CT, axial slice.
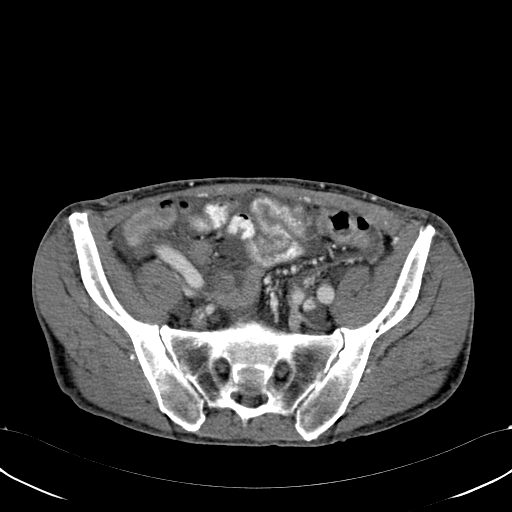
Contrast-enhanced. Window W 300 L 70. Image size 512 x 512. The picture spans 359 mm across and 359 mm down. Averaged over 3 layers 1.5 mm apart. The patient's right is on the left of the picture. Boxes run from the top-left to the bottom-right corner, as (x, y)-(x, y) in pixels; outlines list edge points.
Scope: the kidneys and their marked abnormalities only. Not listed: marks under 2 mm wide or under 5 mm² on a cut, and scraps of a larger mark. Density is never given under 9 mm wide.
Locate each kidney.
The slice lies below the level of the kidney, by about 7 cm; no kidney tissue is cut.
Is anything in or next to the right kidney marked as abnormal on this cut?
No.
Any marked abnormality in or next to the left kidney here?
No.